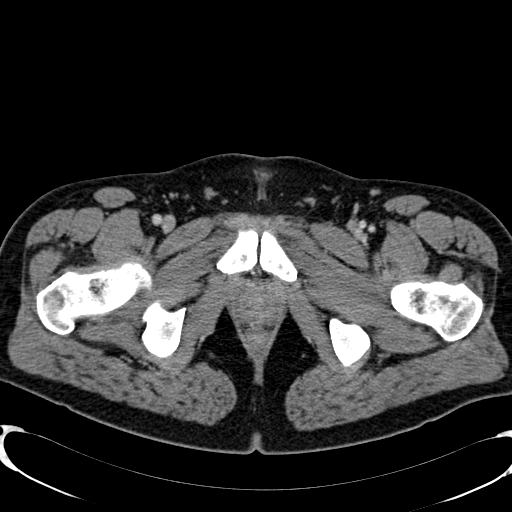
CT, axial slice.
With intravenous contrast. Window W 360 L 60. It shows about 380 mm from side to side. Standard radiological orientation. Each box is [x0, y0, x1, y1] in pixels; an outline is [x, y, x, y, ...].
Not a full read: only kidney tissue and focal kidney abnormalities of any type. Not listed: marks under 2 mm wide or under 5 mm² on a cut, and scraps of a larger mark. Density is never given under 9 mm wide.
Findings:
The slice lies below the level of the kidneys, by roughly 25 cm; no kidney tissue is cut.